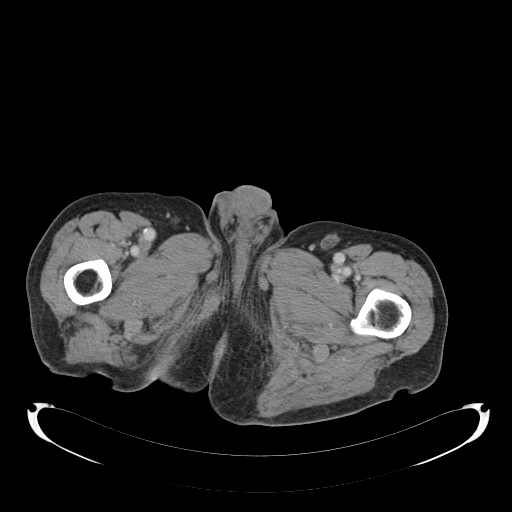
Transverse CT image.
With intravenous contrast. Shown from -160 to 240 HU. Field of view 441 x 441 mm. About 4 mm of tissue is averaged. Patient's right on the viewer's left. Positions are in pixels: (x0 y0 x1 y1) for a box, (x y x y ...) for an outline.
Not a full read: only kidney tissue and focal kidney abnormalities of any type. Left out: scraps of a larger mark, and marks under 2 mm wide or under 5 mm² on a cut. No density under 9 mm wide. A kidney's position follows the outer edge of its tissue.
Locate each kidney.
No kidney is on this slice, which lies about 21 cm below the level of the kidneys.
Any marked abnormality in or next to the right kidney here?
No.
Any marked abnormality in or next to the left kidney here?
No.